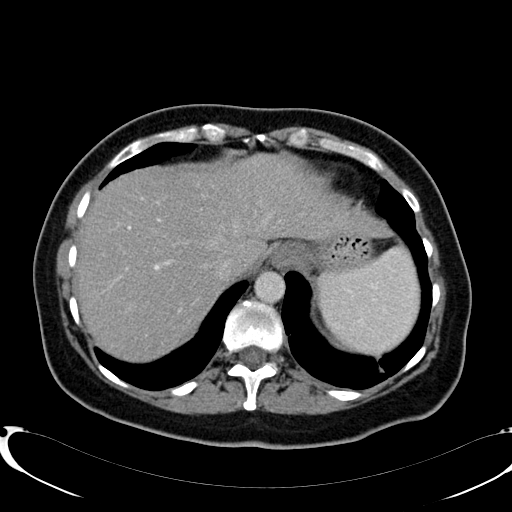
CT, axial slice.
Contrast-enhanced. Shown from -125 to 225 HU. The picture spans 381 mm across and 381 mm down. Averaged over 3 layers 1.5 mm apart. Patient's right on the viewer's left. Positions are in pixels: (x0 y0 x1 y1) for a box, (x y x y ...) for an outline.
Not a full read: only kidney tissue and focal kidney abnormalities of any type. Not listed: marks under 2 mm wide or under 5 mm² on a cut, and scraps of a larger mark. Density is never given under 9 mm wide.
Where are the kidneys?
The slice lies above the level of the kidneys, by roughly 3 cm; no kidney tissue is cut.
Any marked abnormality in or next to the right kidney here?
No.
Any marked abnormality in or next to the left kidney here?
No.